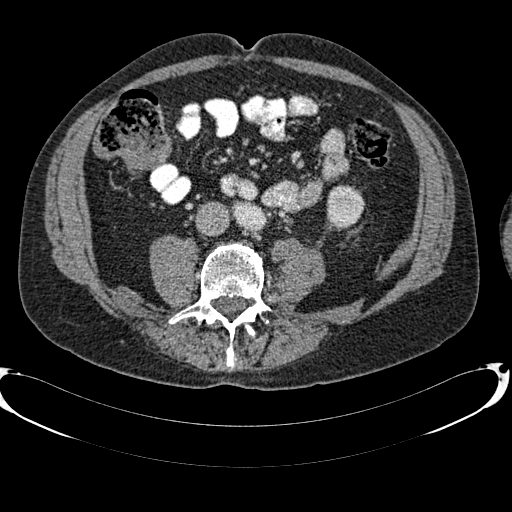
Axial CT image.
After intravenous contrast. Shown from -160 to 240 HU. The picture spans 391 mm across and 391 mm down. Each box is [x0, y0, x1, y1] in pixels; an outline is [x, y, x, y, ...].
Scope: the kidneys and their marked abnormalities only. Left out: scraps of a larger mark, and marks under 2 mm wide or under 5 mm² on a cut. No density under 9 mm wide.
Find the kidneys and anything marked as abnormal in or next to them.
No right kidney on this image. Left kidney tissue: outline [338, 186, 351, 187, 352, 189, 359, 192, 363, 196, 364, 200, 364, 210, 359, 220, 351, 227, 343, 229, 333, 227, 327, 220, 327, 199, 329, 198, 331, 190]; the slice crosses its lower pole.
No lesion is recorded in the left kidney on this cut.